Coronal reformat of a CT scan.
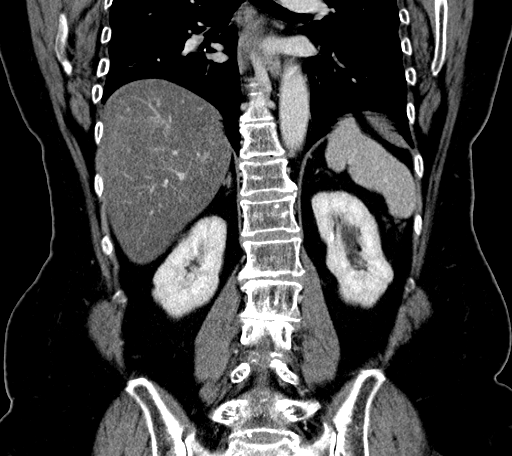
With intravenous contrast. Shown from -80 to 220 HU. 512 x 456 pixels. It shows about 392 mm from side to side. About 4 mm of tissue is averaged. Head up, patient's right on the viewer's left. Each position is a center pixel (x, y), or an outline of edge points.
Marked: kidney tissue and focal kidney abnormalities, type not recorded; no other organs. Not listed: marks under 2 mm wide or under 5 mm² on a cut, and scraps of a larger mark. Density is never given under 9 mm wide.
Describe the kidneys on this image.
Right kidney tissue: outline (207, 217) (219, 217) (225, 222) (226, 226) (226, 239) (223, 261) (218, 275) (217, 286) (211, 297) (203, 305) (188, 312) (183, 316) (176, 317) (172, 315) (155, 297) (153, 292) (154, 277) (183, 238) (200, 220). Left kidney tissue: outline (341, 192) (349, 194) (358, 199) (373, 216) (377, 223) (382, 253) (393, 271) (393, 278) (383, 294) (373, 304) (369, 306) (360, 306) (350, 302) (341, 293) (338, 282) (327, 265) (327, 248) (317, 227) (312, 207) (312, 198) (317, 194).
No lesion is recorded in either kidney on this cut.